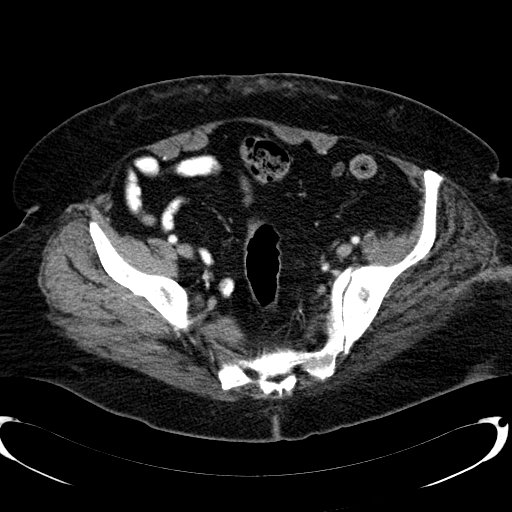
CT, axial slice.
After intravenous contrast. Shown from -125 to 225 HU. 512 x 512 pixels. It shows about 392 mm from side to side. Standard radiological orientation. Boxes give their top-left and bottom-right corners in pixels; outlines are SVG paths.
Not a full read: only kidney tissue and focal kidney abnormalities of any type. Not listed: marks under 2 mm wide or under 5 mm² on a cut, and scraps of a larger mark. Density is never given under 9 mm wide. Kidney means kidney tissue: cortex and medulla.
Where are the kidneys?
This slice is about 12 cm below the level of the kidneys and shows no kidney.
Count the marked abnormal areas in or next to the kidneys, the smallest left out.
None.